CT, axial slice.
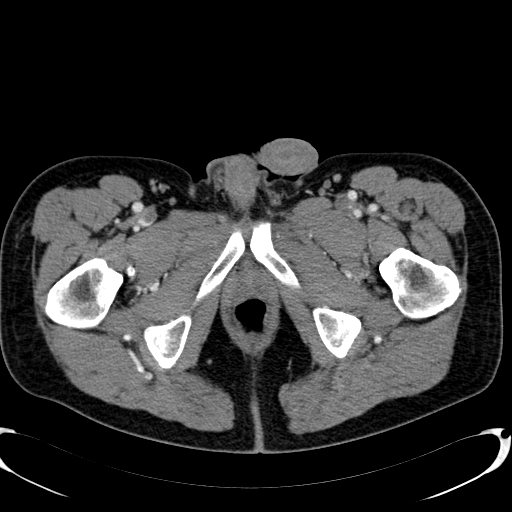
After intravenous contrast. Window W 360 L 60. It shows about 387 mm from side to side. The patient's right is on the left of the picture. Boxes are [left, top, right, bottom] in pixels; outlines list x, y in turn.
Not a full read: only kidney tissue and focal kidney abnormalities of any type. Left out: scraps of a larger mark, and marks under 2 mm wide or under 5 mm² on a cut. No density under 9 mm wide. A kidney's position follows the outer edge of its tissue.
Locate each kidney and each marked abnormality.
This slice is roughly 27 cm below the level of the kidney and shows no kidney.